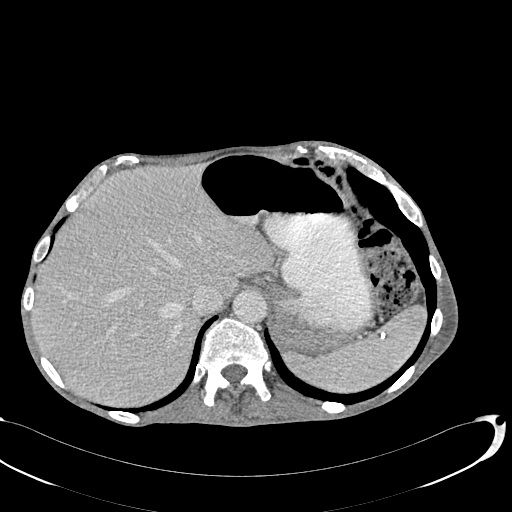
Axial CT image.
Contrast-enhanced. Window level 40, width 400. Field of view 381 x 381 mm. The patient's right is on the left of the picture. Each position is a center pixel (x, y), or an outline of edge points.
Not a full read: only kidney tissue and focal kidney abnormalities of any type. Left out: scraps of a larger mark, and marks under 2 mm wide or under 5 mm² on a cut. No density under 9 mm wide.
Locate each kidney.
This slice is about 7 cm above the level of the kidney and shows no kidney.
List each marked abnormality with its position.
None.